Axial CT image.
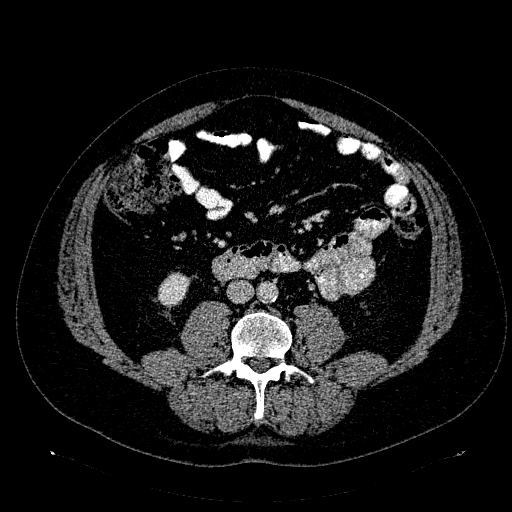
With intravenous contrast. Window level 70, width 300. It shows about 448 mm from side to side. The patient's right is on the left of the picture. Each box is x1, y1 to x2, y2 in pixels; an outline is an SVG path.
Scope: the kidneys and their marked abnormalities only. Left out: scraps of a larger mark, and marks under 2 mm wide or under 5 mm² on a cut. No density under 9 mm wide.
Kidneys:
Right kidney tissue: outline M175 272L184 274L189 279V287L187 288L186 294L181 302L177 305H166L161 301L159 297V289L161 283L171 273Z; the slice crosses its lower pole. The left kidney is not seen on this cut.